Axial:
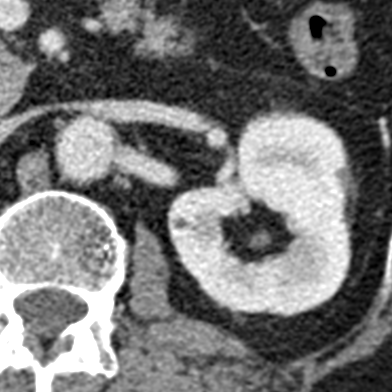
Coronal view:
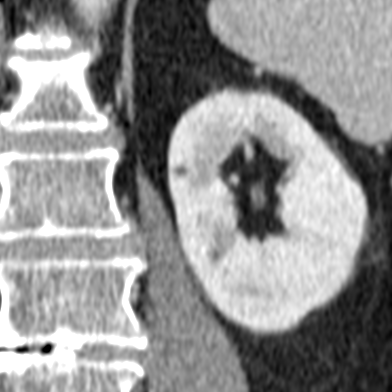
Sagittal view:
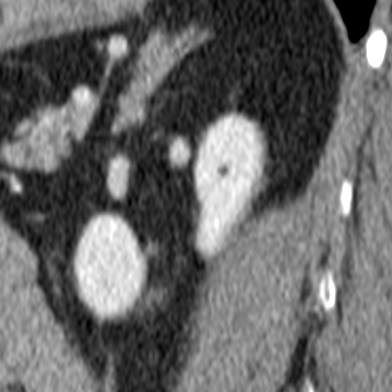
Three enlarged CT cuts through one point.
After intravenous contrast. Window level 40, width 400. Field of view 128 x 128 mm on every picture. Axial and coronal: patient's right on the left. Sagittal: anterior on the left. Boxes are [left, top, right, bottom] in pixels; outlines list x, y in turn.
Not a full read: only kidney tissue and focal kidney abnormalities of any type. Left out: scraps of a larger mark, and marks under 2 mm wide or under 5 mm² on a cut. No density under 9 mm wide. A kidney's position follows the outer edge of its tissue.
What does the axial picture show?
Left kidney tissue: outline [276, 110, 305, 114, 324, 123, 337, 136, 341, 146, 346, 152, 348, 225, 350, 227, 350, 259, 348, 261, 346, 277, 343, 281, 341, 280, 339, 282, 337, 287, 325, 299, 326, 302, 318, 302, 314, 306, 294, 315, 274, 315, 266, 311, 239, 311, 223, 306, 217, 302, 204, 289, 200, 281, 183, 266, 178, 253, 174, 249, 174, 244, 168, 230, 168, 212, 172, 204, 181, 195, 192, 190, 205, 190, 226, 184, 236, 186, 238, 184, 240, 149, 242, 147, 242, 134, 244, 130, 248, 124, 260, 114, 274, 112].
[{"finding": "focal abnormality", "kidney": "left", "notes": "smaller than 5 mm in this plane", "location": "[173, 216, 190, 232]"}]
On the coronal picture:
Left kidney tissue: outline [223, 91, 234, 91, 241, 94, 265, 94, 274, 99, 282, 99, 294, 108, 312, 124, 321, 139, 345, 165, 362, 189, 367, 207, 367, 225, 363, 244, 340, 291, 314, 310, 300, 324, 289, 329, 264, 330, 241, 325, 234, 321, 220, 306, 205, 282, 187, 263, 179, 238, 176, 211, 168, 182, 168, 151, 173, 133, 181, 120, 200, 100].
[{"finding": "focal abnormality", "kidney": "left", "notes": "smaller than 5 mm in this plane", "location": "[174, 162, 190, 179]"},
{"finding": "focal abnormality", "kidney": "left", "notes": "under 5 mm on this cut", "location": "[207, 247, 226, 263]"}]
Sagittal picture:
Left kidney tissue: in two parts, outline [96, 213, 117, 213, 126, 218, 131, 230, 135, 234, 136, 242, 144, 262, 140, 277, 140, 301, 132, 311, 126, 312, 120, 316, 102, 316, 97, 312, 85, 296, 76, 268, 78, 253, 90, 217] and outline [234, 114, 242, 114, 250, 118, 257, 132, 262, 150, 262, 177, 247, 217, 238, 225, 218, 251, 201, 251, 196, 240, 197, 212, 200, 208, 200, 203, 193, 175, 200, 157, 203, 142, 221, 120].
[{"finding": "focal abnormality", "kidney": "left", "notes": "under 5 mm on this cut", "location": "[216, 162, 231, 179]"}]
Axial [173, 216, 190, 232], coronal [174, 162, 190, 179] and sagittal [216, 162, 231, 179] show the same focal abnormality: left kidney, medial part, at the junction of the mid portion and upper pole, axial size under 5 mm.